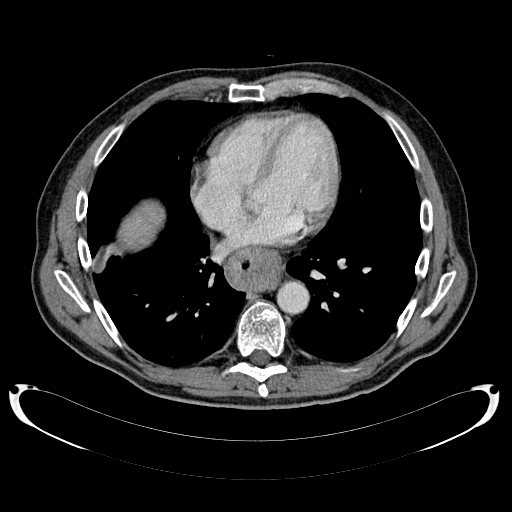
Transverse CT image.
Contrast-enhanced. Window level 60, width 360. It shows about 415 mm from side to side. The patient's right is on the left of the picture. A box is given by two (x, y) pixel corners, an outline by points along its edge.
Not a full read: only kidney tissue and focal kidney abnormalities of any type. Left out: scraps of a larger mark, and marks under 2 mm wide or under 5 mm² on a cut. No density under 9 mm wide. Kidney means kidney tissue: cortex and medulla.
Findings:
No kidney is on this slice, which lies about 10 cm above the level of the kidneys.